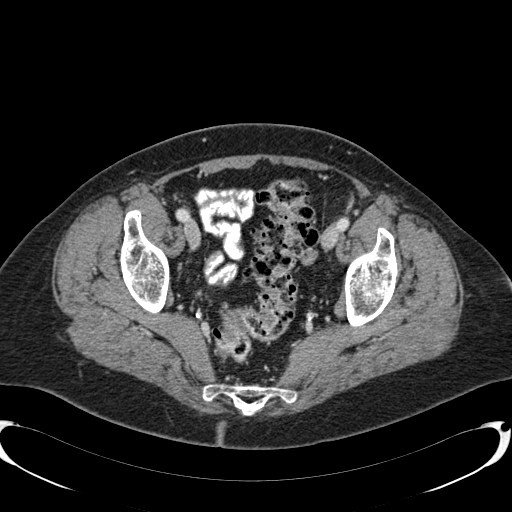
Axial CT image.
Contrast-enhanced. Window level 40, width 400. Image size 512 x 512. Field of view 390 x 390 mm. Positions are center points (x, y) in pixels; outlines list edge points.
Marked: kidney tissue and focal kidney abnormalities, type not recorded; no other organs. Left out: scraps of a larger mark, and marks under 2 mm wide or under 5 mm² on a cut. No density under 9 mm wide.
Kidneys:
The slice lies below the level of the kidney, by about 12 cm; no kidney tissue is cut.